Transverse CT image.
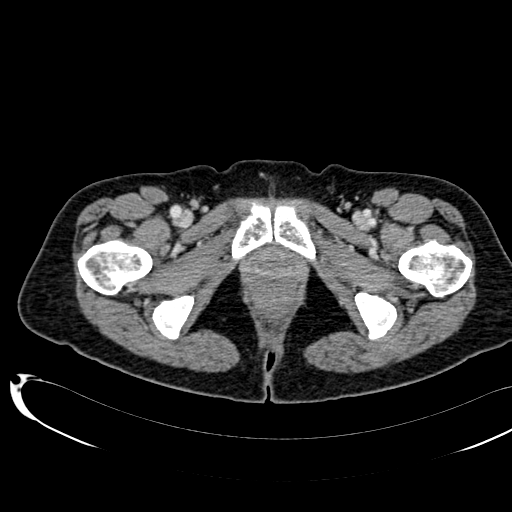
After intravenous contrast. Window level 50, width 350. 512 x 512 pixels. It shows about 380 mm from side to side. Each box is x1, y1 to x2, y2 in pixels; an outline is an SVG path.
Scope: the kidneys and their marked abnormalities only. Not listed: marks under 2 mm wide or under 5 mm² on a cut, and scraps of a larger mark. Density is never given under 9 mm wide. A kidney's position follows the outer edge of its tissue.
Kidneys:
The slice lies below the level of the kidneys, by about 20 cm; no kidney tissue is cut.